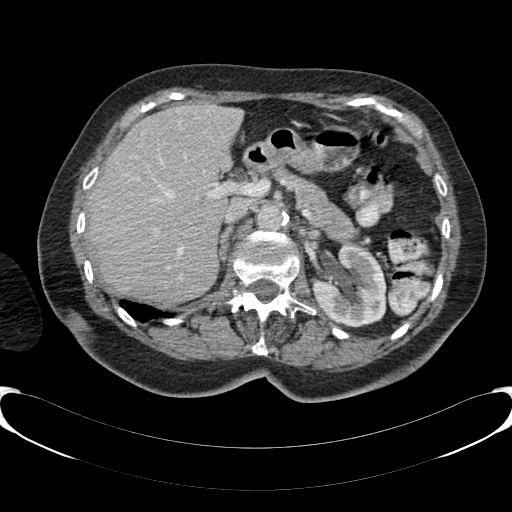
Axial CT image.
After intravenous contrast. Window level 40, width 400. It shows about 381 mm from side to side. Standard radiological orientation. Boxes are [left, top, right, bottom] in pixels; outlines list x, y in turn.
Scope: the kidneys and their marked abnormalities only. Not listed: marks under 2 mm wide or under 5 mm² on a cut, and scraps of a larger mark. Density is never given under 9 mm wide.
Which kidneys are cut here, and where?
The right kidney is not seen on this cut. Left kidney tissue: [312, 244, 389, 329]; the slice crosses its mid portion.
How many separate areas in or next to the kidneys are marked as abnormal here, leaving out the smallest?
None.
No focal abnormality is marked in the left kidney on this image.